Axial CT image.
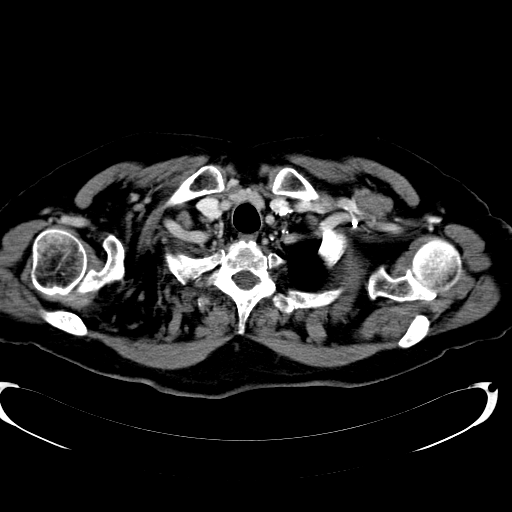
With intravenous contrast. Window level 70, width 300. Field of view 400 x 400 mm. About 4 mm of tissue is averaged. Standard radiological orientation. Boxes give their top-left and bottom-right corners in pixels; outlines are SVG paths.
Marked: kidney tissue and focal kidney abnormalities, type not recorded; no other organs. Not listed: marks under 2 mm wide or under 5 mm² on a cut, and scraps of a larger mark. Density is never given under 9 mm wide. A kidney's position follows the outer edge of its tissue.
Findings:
No kidney is on this slice, which lies roughly 28 cm above the level of the kidneys.